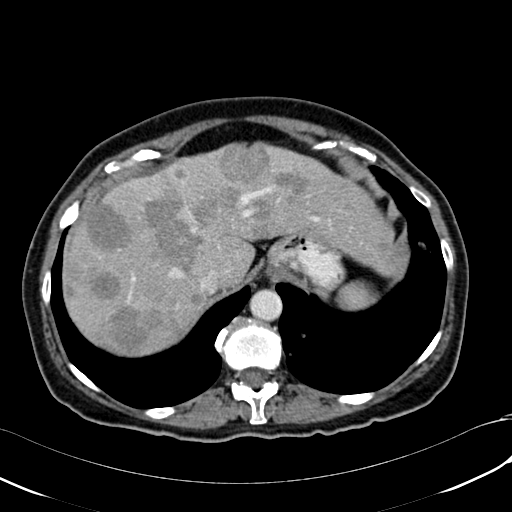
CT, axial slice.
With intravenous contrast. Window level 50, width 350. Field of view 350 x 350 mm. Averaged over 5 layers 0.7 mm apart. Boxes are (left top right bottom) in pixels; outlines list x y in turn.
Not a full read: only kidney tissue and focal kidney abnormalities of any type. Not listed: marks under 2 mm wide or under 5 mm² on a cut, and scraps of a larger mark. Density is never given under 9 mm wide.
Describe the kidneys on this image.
No kidney is on this slice, which lies about 3 cm above the level of the kidneys.